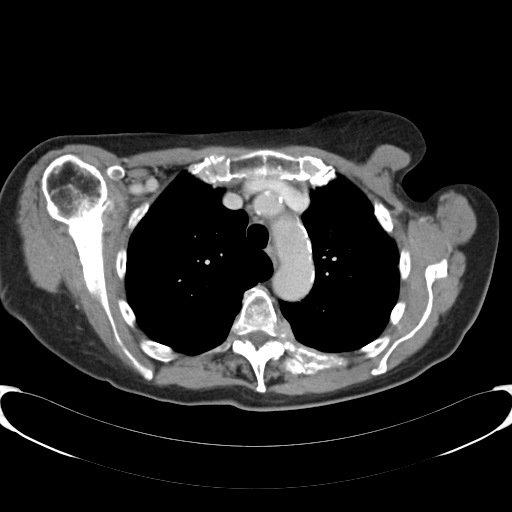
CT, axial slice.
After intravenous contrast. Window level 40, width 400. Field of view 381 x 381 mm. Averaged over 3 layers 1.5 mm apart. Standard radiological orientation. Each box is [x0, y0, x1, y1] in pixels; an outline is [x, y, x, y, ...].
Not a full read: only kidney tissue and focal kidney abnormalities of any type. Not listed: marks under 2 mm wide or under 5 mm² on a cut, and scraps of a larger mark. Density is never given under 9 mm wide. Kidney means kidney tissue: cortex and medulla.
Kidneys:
No kidney is on this slice, which lies about 15 cm above the level of the kidneys.